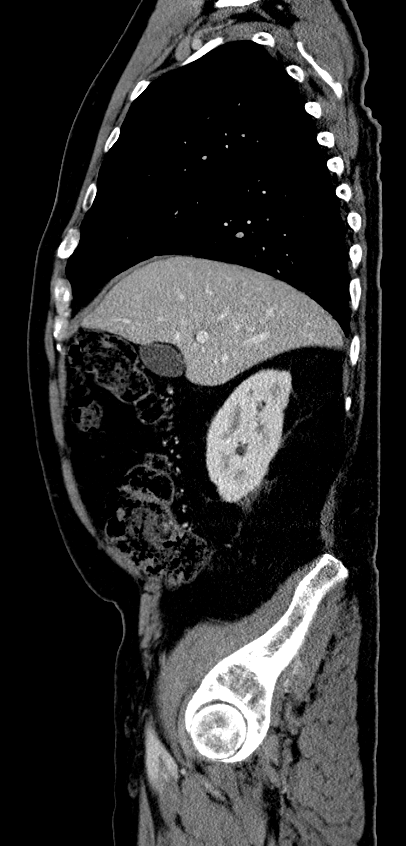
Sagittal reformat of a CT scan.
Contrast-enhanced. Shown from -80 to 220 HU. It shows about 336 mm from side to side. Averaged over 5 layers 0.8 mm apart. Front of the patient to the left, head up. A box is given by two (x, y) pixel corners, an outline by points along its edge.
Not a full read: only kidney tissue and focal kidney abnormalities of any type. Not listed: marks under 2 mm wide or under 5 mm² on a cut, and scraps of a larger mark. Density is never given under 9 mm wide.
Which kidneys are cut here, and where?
Right kidney tissue: (205, 368)-(293, 504).
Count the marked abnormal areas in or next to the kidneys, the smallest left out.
None to list on this cut.